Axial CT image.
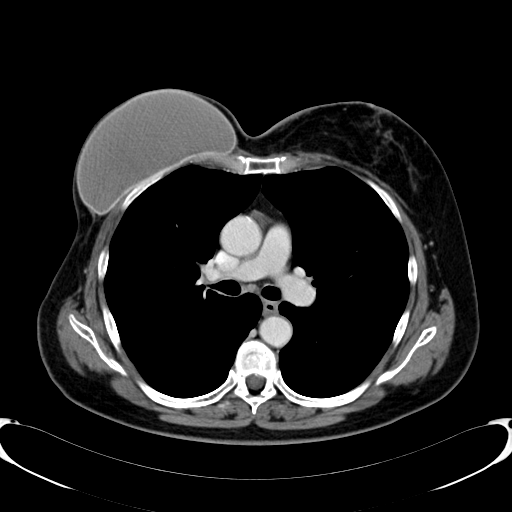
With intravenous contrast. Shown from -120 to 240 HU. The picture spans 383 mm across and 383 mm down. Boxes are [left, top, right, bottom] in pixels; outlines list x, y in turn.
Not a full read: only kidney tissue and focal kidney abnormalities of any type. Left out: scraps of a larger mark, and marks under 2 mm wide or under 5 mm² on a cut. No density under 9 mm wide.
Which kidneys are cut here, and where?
No kidney is on this slice, which lies about 15 cm above the level of the kidneys.
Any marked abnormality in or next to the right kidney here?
No.
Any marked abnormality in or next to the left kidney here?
No.